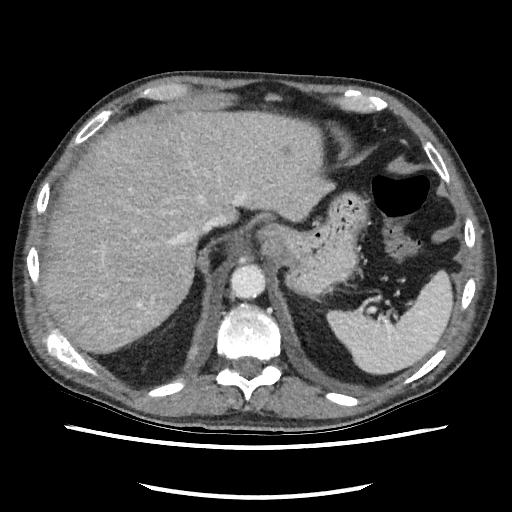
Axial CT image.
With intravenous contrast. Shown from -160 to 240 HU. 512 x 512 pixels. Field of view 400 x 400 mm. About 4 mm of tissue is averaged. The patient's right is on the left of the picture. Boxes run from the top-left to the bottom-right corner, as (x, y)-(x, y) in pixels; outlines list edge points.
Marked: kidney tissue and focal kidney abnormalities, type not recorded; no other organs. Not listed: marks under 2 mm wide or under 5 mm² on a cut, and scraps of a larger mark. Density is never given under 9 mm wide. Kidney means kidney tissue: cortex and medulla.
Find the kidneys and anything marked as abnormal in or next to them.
This slice is less than 3 cm above the level of the kidneys and shows no kidney.